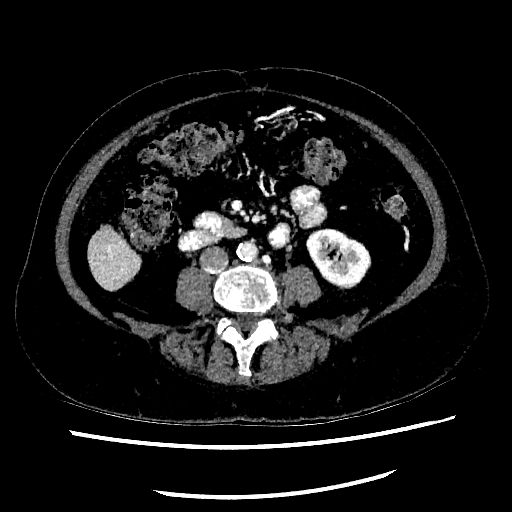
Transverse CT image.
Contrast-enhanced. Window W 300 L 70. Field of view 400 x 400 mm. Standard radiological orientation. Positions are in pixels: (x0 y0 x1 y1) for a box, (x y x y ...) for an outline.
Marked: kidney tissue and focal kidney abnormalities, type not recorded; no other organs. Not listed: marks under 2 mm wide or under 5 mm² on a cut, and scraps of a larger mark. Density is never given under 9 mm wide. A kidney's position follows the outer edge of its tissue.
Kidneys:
The right kidney is not seen on this cut. The left renal parenchyma is at (305 227 373 289); the slice crosses its lower pole.
No focal abnormality is recorded in the left kidney on this cut.